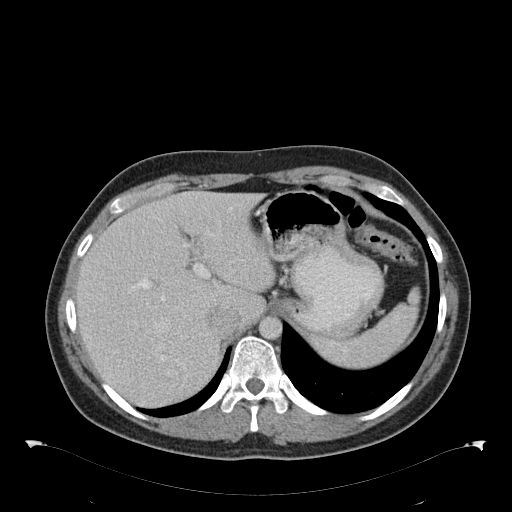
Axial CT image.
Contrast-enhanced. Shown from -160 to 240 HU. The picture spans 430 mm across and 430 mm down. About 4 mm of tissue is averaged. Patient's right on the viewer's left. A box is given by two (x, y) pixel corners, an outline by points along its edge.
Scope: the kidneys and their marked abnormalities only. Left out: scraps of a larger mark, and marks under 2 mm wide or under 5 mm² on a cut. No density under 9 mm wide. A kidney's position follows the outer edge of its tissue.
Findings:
The slice lies above the level of the kidneys, by roughly 3 cm; no kidney tissue is cut.